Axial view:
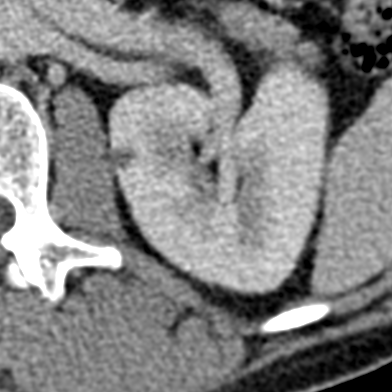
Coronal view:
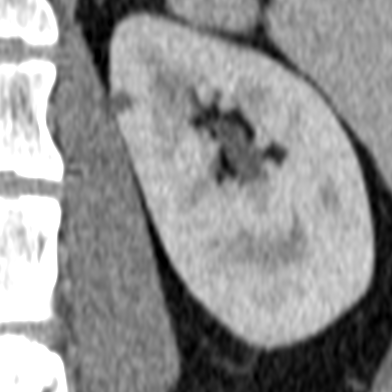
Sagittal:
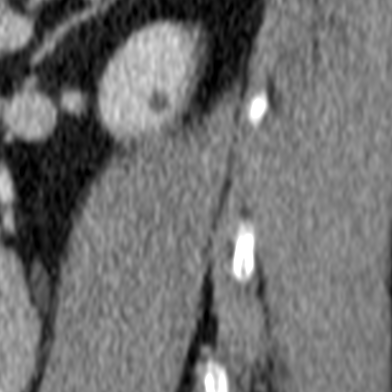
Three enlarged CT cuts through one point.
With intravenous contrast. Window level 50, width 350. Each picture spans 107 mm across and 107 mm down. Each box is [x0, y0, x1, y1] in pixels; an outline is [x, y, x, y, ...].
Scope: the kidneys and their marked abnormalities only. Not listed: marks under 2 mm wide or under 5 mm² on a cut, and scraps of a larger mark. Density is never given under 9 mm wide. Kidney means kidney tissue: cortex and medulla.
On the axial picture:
Left kidney tissue: outline [280, 63, 294, 63, 311, 78, 322, 84, 330, 94, 330, 139, 325, 154, 325, 167, 322, 172, 322, 198, 320, 210, 312, 223, 302, 253, 284, 281, 271, 292, 244, 295, 223, 289, 217, 284, 211, 284, 188, 274, 165, 259, 142, 233, 119, 190, 119, 168, 131, 158, 132, 153, 130, 150, 119, 150, 114, 146, 111, 141, 109, 117, 125, 96, 138, 92, 135, 89, 160, 86, 165, 83, 182, 83, 187, 88, 197, 91, 208, 102, 208, 107, 215, 112, 216, 119, 208, 126, 203, 136, 199, 133, 198, 134, 198, 138, 193, 143, 195, 160, 205, 170, 211, 192, 217, 200, 235, 200, 241, 191, 241, 179, 236, 174, 236, 162, 233, 157, 236, 130, 246, 117, 261, 80, 270, 68], at the level of its upper pole.
0.6 x 0.5 cm abnormality of the left kidney, medial part, at [109, 148, 134, 167].
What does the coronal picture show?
Left kidney tissue: outline [145, 16, 175, 21, 182, 26, 190, 27, 194, 31, 208, 37, 214, 37, 233, 47, 250, 48, 264, 55, 307, 86, 313, 88, 315, 94, 325, 100, 347, 132, 354, 156, 360, 167, 371, 214, 372, 268, 369, 283, 365, 290, 330, 323, 294, 341, 287, 341, 278, 345, 252, 344, 245, 337, 232, 330, 194, 296, 175, 272, 150, 213, 148, 202, 133, 171, 125, 140, 119, 129, 121, 113, 130, 106, 130, 101, 121, 93, 114, 92, 111, 86, 111, 47, 119, 28, 125, 21, 136, 20].
- Abnormality of the left kidney, medial upper pole, 0.6 x 0.5 cm, outline [114, 92, 124, 93, 131, 100, 131, 107, 120, 112, 116, 111, 112, 107, 111, 103, 111, 94].
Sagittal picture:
Left kidney tissue: outline [163, 26, 181, 28, 190, 39, 188, 52, 190, 85, 184, 94, 188, 101, 171, 103, 166, 94, 153, 93, 150, 96, 150, 106, 161, 119, 167, 122, 168, 128, 151, 131, 129, 142, 116, 134, 111, 128, 104, 113, 99, 89, 105, 75, 114, 66, 130, 41, 148, 28].
- 0.5 x 0.4 cm abnormality of the left kidney, at [148, 90, 167, 114].
The abnormality at [109, 148, 134, 167] (axial), [109, 90, 133, 114] (coronal) and [148, 90, 167, 114] (sagittal) is one and the same: left kidney, medial upper pole, 6 x 4 x 5 mm (transverse x AP x craniocaudal).